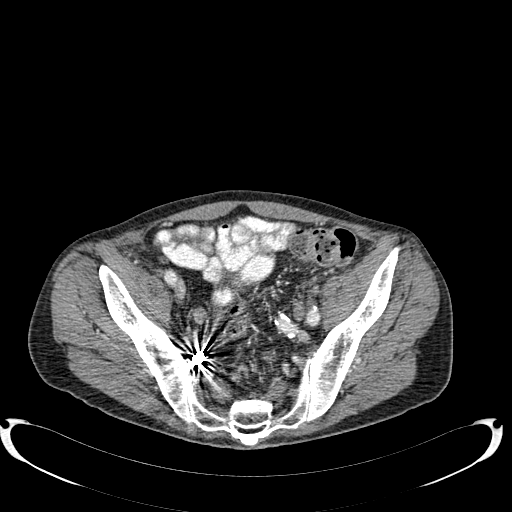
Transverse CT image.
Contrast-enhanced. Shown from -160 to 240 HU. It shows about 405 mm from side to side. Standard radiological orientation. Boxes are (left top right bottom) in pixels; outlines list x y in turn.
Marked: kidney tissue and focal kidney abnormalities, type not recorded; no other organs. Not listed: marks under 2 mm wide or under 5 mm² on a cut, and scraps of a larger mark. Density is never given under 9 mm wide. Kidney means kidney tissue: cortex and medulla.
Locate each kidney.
The slice lies below the level of the kidney, by about 9 cm; no kidney tissue is cut.
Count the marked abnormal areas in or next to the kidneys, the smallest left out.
None.